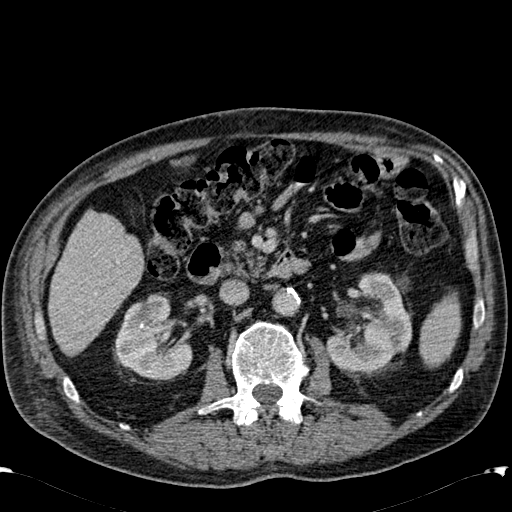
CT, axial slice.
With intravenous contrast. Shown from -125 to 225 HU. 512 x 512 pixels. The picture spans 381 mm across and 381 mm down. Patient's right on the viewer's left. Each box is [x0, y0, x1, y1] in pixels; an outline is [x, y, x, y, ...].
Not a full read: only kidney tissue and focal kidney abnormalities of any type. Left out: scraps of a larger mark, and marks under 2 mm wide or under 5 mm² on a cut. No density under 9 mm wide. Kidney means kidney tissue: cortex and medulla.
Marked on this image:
The right renal parenchyma is at [114, 293, 194, 381]; the slice crosses its middle third. The left renal parenchyma is at [325, 270, 414, 374]; the slice crosses its middle third.